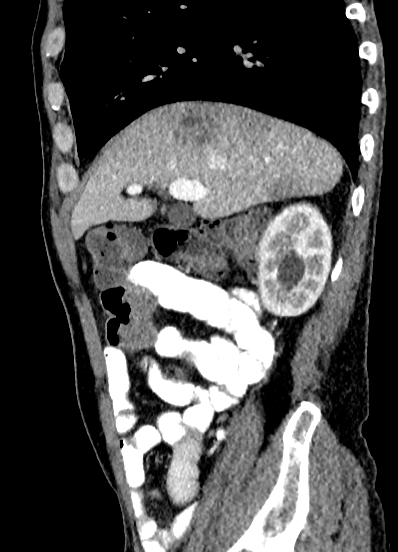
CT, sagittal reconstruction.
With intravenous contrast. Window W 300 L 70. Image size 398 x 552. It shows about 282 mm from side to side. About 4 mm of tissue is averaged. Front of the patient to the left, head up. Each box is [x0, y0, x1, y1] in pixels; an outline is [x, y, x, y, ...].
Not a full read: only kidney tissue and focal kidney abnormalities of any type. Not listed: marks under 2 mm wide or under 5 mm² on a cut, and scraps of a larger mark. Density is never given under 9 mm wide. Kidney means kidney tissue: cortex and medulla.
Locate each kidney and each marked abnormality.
Right kidney tissue: outline [294, 205, 310, 205, 317, 208, 330, 228, 333, 244, 330, 273, 327, 276, 319, 297, 309, 310, 304, 314, 295, 317, 278, 317, 270, 313, 265, 308, 262, 302, 259, 282, 259, 246, 262, 236, 269, 222, 285, 208].
- Focal lesion of the right kidney, 30 by 28 mm, outline [286, 249, 295, 250, 307, 262, 311, 259, 316, 261, 316, 267, 314, 269, 309, 269, 307, 266, 306, 268, 303, 279, 300, 280, 298, 285, 292, 289, 287, 289, 286, 284, 278, 280, 277, 278, 278, 269, 273, 263, 279, 253]; mean about 25 HU, lower than the kidney tissue beside it (about 125 HU).